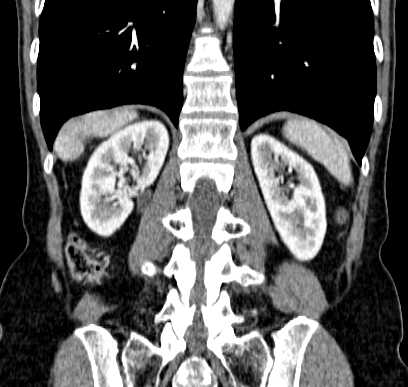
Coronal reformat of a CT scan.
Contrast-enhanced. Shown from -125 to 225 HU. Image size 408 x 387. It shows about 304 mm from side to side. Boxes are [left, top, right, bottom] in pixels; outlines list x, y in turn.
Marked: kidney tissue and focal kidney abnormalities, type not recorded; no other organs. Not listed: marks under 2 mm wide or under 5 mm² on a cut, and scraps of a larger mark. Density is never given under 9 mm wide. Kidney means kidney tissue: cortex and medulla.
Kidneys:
Right kidney tissue: [78, 117, 171, 238]. The left renal parenchyma is at [249, 131, 329, 262].
No focal abnormality is marked in either kidney on this image.